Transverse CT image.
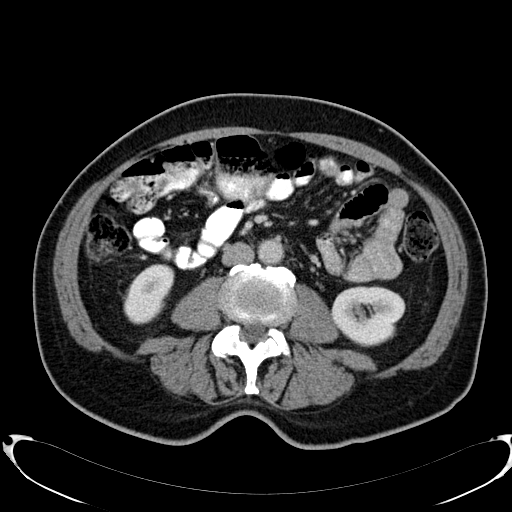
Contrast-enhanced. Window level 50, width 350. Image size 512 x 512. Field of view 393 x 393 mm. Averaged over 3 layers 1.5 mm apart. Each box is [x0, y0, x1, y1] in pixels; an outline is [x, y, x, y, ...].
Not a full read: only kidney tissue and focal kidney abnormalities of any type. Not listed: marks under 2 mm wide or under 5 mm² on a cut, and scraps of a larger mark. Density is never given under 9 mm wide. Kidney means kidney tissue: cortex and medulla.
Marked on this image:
Right kidney [123, 262, 177, 325], at the level of its lower third. The left renal parenchyma is at [330, 285, 407, 347], cut through its lower third.
No abnormality is recorded in either kidney on this cut.